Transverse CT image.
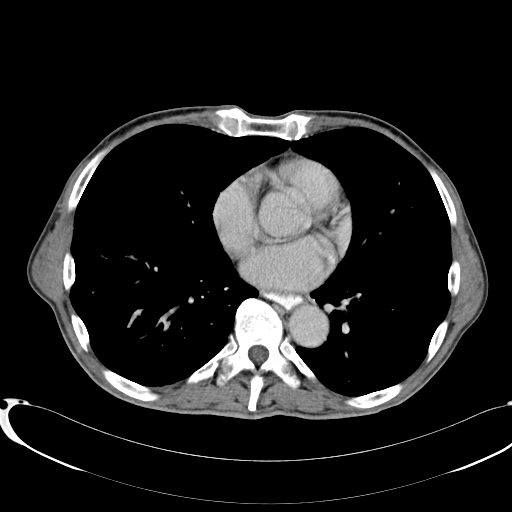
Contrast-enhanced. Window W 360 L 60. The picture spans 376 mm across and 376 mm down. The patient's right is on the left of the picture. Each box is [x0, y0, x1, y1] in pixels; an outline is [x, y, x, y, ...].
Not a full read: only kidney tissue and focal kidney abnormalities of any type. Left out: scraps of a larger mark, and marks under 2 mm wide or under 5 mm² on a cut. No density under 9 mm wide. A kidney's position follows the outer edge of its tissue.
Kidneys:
This slice is roughly 9 cm above the level of the kidneys and shows no kidney.